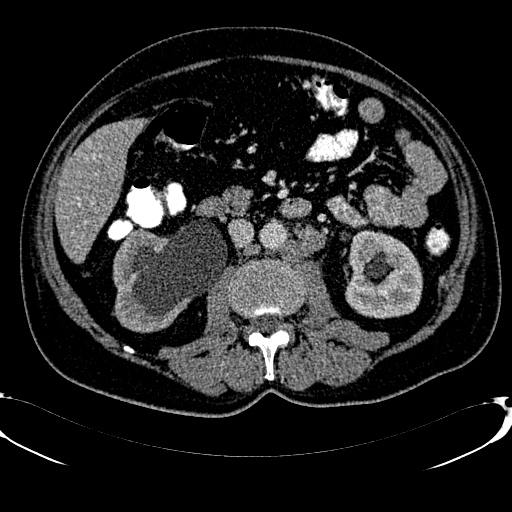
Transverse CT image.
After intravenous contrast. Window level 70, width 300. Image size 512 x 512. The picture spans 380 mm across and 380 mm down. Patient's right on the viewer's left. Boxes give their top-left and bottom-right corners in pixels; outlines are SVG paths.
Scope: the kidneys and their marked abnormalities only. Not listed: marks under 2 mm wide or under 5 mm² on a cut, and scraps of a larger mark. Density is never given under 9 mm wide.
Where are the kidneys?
Right kidney x1=111 y1=228 x2=191 y2=334. Left kidney tissue: x1=343 y1=228 x2=425 y2=320.
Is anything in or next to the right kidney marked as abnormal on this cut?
No. The right kidney shows no marked lesion here.
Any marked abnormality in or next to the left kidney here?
No. The left kidney shows no marked lesion here.